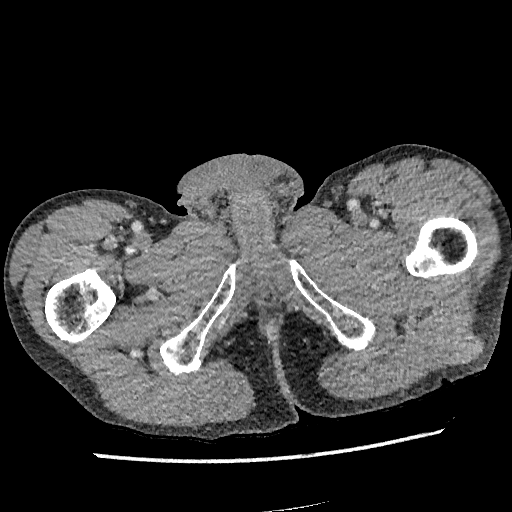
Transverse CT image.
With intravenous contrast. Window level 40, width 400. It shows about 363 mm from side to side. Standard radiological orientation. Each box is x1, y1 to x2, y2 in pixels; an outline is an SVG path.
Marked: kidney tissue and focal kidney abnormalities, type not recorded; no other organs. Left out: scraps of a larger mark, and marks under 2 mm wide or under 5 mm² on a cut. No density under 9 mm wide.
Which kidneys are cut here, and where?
No kidney is on this slice, which lies about 21 cm below the level of the kidneys.
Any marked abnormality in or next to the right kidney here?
No.
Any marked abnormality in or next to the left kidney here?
No.